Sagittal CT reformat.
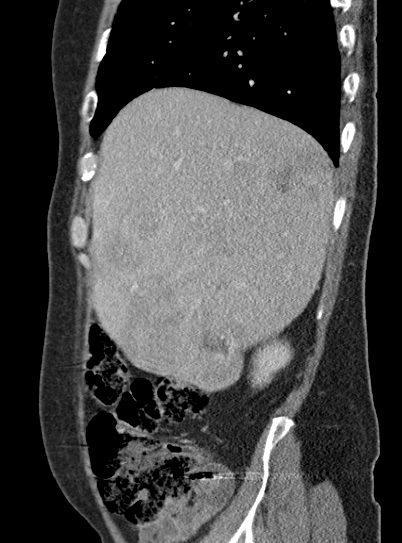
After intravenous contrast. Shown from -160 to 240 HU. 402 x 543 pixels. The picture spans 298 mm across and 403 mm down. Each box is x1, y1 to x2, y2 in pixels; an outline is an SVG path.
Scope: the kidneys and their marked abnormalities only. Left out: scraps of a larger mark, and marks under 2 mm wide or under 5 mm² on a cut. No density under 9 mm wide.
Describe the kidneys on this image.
Right kidney tissue: outline M274 342H281L286 344L291 351V359L287 364L284 365L274 374L273 378L269 383L261 386L254 385L252 379V368L258 349L259 347L265 344Z.
The right kidney shows no marked focal lesion here.